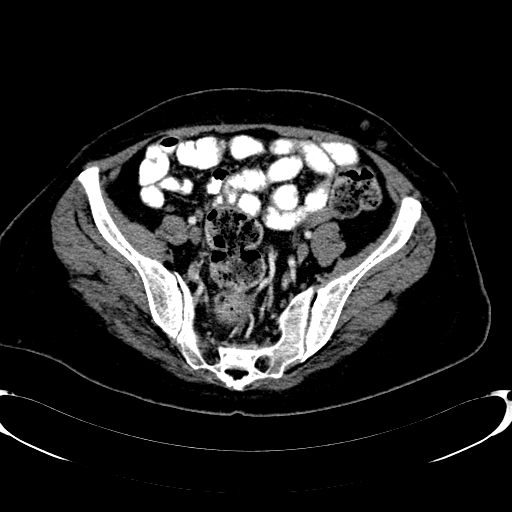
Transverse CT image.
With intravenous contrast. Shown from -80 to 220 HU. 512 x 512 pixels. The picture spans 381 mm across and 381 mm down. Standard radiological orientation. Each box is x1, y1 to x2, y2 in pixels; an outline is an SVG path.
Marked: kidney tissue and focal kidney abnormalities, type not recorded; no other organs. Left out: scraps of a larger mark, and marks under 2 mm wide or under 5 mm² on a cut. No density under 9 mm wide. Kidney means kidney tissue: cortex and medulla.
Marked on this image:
This slice is about 9 cm below the level of the kidneys and shows no kidney.